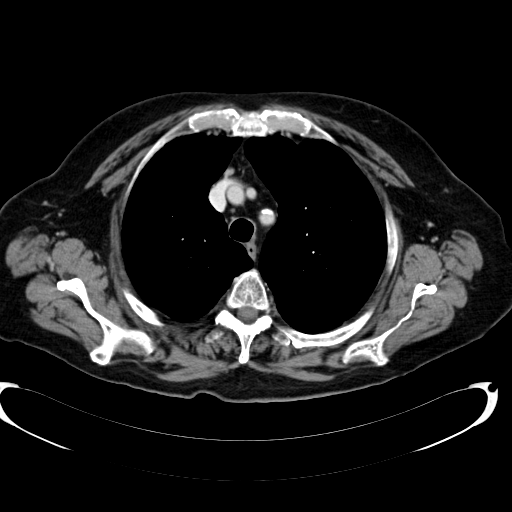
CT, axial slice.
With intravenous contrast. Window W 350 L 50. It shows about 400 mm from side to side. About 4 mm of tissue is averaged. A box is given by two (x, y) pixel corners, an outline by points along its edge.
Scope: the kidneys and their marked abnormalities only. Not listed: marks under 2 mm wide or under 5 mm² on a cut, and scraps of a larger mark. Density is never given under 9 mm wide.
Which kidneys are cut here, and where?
No kidney is on this slice, which lies roughly 24 cm above the level of the kidneys.
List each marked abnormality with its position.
None.